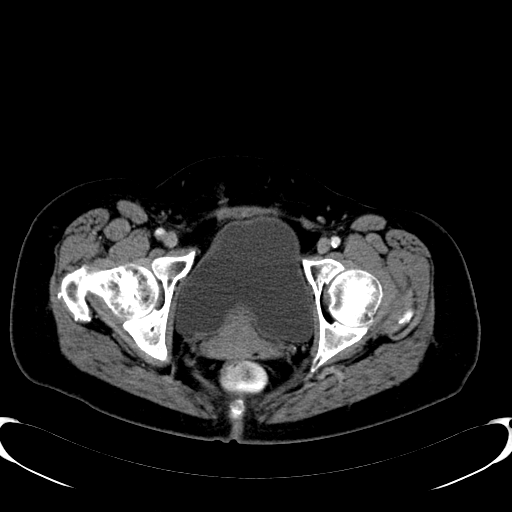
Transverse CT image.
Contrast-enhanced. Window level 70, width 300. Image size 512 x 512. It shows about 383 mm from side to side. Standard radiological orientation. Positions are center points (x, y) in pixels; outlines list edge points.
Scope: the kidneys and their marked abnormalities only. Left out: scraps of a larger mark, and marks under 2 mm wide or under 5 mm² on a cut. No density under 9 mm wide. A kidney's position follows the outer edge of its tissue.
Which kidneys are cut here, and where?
The slice lies below the level of the kidneys, by about 16 cm; no kidney tissue is cut.
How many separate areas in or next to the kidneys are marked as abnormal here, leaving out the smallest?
None.